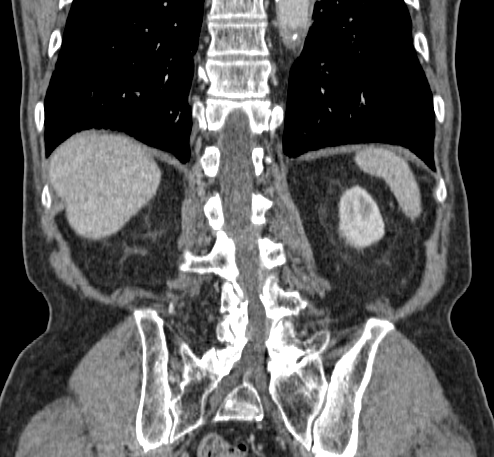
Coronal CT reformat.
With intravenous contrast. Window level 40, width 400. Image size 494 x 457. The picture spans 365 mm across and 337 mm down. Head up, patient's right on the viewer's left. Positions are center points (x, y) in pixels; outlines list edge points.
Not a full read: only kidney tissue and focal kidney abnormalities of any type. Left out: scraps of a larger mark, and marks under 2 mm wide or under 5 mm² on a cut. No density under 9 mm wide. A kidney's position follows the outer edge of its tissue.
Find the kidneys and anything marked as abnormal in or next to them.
No right kidney on this image. Left kidney tissue: outline (350, 187) (364, 187) (375, 200) (384, 223) (384, 234) (381, 238) (379, 240) (374, 240) (366, 246) (359, 246) (357, 244) (354, 244) (341, 231) (341, 217) (339, 215) (339, 206) (341, 204) (342, 196).
No focal abnormality is marked in the left kidney on this image.